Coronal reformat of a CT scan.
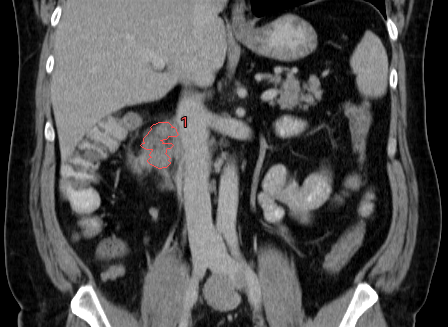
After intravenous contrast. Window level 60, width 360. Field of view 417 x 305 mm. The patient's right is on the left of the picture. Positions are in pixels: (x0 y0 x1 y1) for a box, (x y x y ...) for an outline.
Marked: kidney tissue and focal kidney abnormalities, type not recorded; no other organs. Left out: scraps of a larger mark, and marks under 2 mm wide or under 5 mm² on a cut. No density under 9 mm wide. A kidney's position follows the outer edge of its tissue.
Right kidney tissue: in two parts, outline (142 147 153 148 154 149 151 155 153 159 151 159 149 161 151 163 155 164 156 168 143 167 140 169 135 169 136 161 139 157) and (168 122 183 144). The left kidney is not seen on this cut.
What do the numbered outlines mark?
1. The right kidney has a focal lesion of 41 x 29 mm, mean about 55 HU, close to the kidney tissue beside it (about 60 HU).